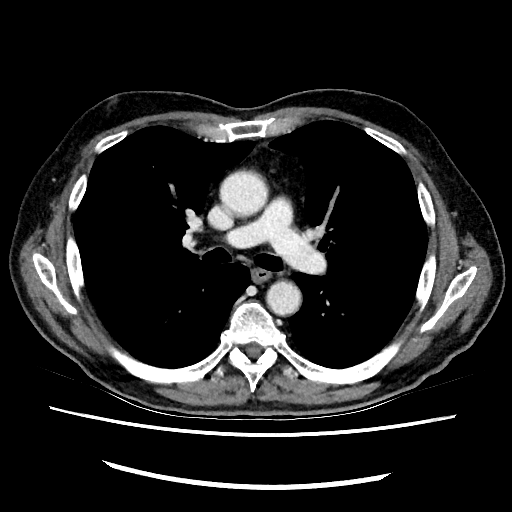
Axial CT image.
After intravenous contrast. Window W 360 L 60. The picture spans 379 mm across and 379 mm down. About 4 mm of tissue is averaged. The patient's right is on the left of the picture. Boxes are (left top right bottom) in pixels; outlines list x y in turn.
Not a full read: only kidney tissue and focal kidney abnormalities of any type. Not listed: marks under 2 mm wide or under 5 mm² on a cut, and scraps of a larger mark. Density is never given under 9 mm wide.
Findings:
The slice lies above the level of the kidneys, by roughly 17 cm; no kidney tissue is cut.